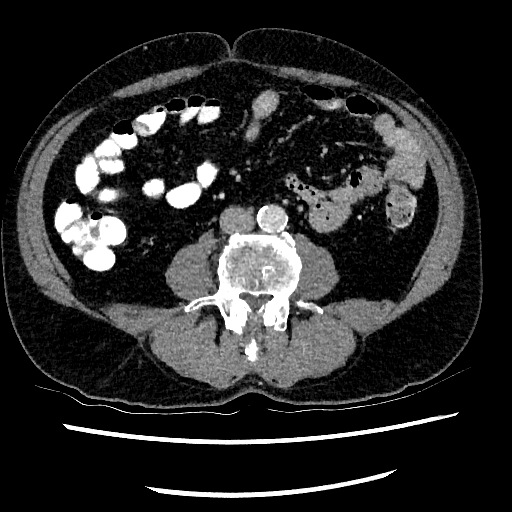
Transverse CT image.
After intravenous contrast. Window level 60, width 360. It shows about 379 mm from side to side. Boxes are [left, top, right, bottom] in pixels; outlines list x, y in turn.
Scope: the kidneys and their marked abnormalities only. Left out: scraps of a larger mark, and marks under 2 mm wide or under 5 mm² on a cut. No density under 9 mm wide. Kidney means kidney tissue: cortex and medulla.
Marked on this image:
The slice lies below the level of the kidneys, by less than 3 cm; no kidney tissue is cut.